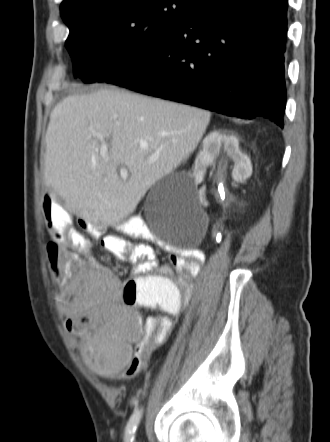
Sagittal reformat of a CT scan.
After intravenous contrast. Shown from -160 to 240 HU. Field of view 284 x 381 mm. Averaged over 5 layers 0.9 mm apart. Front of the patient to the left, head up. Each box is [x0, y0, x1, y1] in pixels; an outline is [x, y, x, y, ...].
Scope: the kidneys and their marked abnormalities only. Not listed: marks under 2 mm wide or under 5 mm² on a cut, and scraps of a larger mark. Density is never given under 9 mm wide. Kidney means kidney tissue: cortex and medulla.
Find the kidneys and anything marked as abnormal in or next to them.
Right kidney tissue: outline [217, 129, 234, 131, 238, 135, 239, 148, 245, 155, 247, 155, 250, 158, 252, 163, 252, 174, 244, 183, 238, 183, 233, 175, 235, 165, 234, 163, 225, 150, 220, 150, 218, 152, 215, 164, 206, 172, 197, 186, 196, 181, 190, 176, 194, 169, 193, 167, 197, 153, 199, 150, 203, 148, 203, 141, 209, 131, 214, 131].
- The right kidney has a lesion of 70 mm, outline [189, 169, 193, 169, 190, 175, 196, 180, 199, 200, 204, 205, 203, 209, 206, 213, 206, 219, 208, 222, 204, 239, 198, 247, 198, 250, 181, 250, 174, 247, 165, 246, 155, 239, 147, 225, 146, 216, 143, 208, 148, 192, 151, 190, 151, 185, 158, 179, 163, 178, 166, 174, 179, 171, 187, 171]; average density 15 HU, near water density, darker than the nearby kidney tissue (about 100 HU).
- Lesion of the right kidney, 6 mm, at [198, 142, 205, 151].
- Lesion of the right kidney, at [239, 147, 246, 152]; under 5 mm on this cut.
- Right renal lesion, at [244, 152, 251, 157]; under 5 mm on this cut.